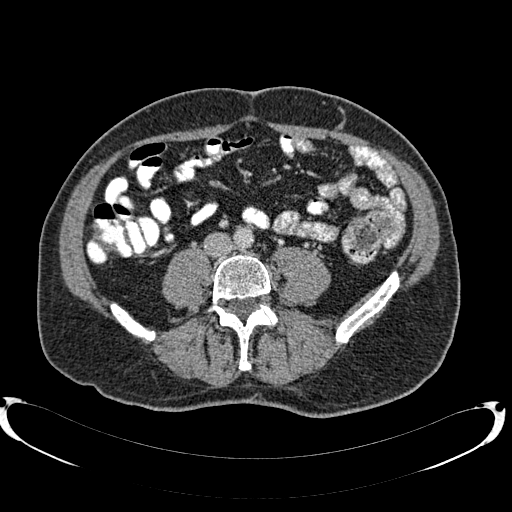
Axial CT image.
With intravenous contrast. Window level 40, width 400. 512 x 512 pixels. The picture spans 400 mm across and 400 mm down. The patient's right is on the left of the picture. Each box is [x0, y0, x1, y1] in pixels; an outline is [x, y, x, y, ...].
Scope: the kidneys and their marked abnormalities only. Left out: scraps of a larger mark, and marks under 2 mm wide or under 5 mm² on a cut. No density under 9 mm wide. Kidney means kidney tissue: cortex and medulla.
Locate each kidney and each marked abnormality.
This slice is less than 3 cm below the level of the kidneys and shows no kidney.